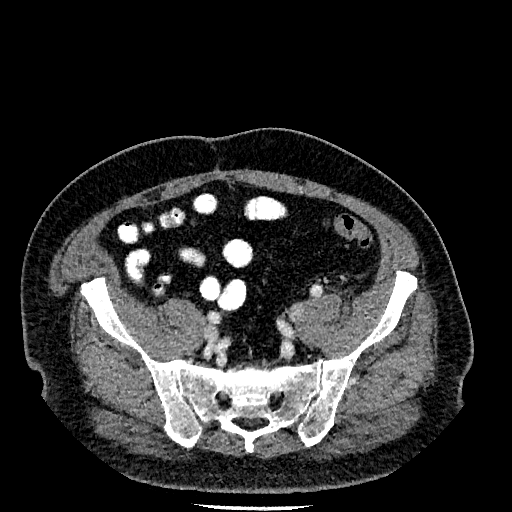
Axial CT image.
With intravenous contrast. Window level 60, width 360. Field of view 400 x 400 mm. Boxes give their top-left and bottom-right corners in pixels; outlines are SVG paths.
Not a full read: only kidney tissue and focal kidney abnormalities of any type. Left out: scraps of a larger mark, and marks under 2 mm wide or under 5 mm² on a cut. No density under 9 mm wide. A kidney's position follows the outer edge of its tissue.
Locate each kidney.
The slice lies below the level of the kidney, by roughly 7 cm; no kidney tissue is cut.
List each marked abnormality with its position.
None.